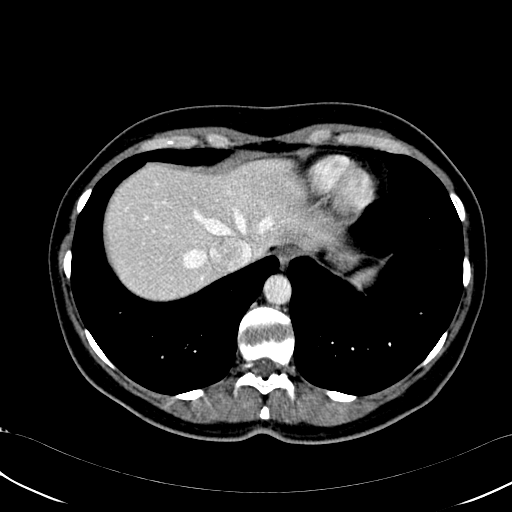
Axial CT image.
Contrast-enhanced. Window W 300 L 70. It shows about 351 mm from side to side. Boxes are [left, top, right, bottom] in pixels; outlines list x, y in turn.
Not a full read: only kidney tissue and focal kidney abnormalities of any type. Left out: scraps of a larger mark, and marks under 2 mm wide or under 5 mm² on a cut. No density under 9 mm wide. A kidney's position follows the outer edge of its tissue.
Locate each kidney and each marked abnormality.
This slice is about 3 cm above the level of the kidneys and shows no kidney.